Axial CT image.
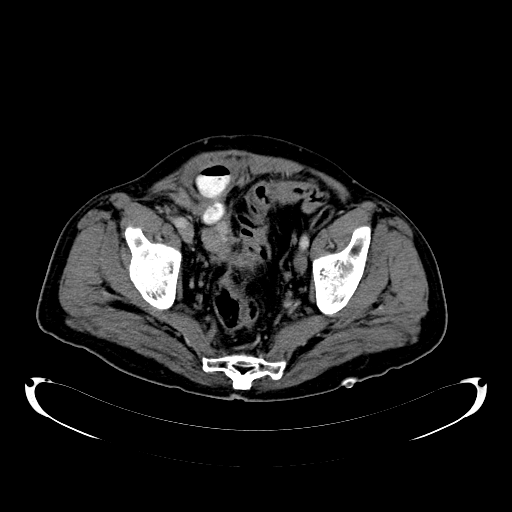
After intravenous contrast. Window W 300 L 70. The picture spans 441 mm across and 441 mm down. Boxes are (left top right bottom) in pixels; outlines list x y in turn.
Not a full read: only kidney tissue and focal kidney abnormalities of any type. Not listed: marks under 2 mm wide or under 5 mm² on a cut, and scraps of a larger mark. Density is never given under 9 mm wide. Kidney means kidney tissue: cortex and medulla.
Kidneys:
No kidney is on this slice, which lies roughly 9 cm below the level of the kidneys.